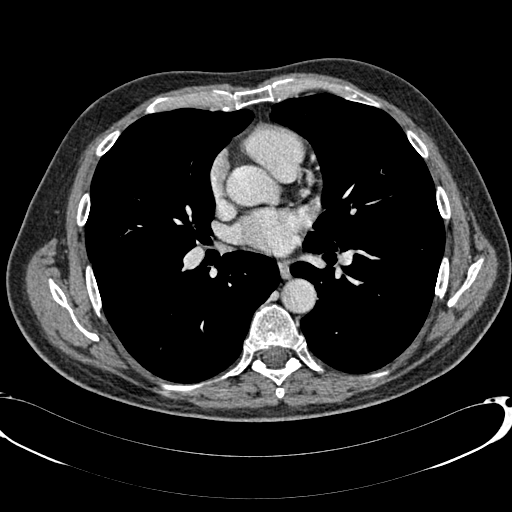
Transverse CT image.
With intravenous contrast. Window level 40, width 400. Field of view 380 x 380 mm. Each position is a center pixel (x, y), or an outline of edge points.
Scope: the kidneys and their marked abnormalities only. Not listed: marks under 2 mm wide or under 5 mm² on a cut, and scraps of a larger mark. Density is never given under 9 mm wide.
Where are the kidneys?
The slice lies above the level of the kidneys, by roughly 11 cm; no kidney tissue is cut.
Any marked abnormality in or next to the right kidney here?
No.
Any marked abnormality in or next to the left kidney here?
No.